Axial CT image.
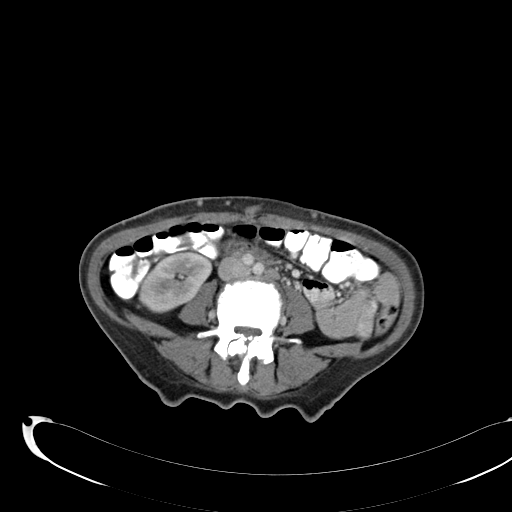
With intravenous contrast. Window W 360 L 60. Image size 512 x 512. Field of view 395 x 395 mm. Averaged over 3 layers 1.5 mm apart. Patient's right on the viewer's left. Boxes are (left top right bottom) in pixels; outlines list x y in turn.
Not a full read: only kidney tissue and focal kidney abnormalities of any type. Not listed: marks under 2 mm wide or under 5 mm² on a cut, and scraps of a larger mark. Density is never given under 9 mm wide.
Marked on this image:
Right kidney tissue: outline (181 253 195 254 205 257 211 265 211 273 200 285 196 294 191 299 169 311 154 311 141 301 141 290 143 283 151 271 160 262 167 257 177 256), at the level of its lower third. No left kidney on this image.
No lesion is recorded in the right kidney on this cut.